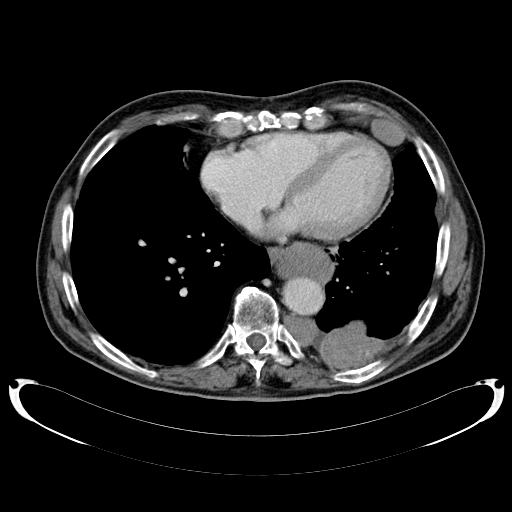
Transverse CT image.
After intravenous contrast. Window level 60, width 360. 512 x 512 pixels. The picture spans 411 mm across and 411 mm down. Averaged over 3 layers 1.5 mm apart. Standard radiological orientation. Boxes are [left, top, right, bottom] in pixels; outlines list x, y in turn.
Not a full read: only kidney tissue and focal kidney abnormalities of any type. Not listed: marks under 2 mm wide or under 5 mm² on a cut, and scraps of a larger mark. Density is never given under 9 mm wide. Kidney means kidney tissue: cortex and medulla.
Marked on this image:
This slice is roughly 8 cm above the level of the kidneys and shows no kidney.